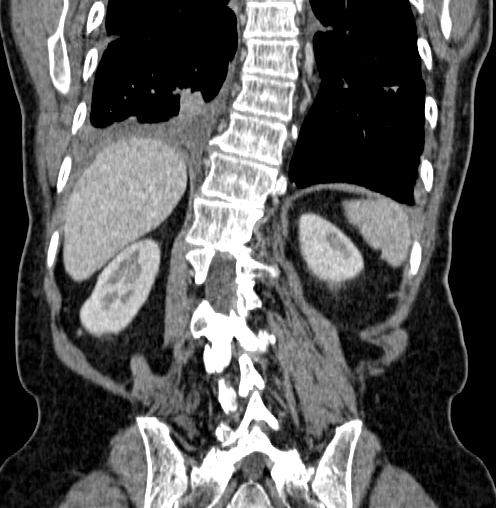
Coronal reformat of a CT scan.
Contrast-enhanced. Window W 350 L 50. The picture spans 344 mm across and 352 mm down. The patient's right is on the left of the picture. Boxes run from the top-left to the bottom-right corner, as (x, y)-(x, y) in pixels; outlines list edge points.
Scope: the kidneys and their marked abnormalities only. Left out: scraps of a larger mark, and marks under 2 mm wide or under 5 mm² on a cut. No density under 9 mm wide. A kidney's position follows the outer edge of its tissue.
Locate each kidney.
The right renal parenchyma is at (81, 236)-(161, 335). The left renal parenchyma is at (298, 212)-(364, 283).
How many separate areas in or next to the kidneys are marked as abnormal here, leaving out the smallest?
None.
No focal abnormality is recorded in either kidney on this cut.